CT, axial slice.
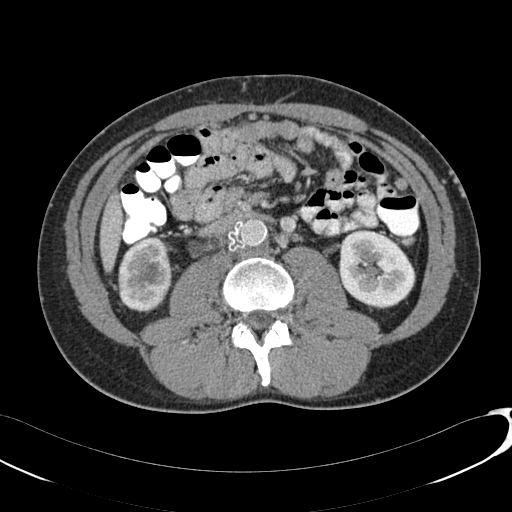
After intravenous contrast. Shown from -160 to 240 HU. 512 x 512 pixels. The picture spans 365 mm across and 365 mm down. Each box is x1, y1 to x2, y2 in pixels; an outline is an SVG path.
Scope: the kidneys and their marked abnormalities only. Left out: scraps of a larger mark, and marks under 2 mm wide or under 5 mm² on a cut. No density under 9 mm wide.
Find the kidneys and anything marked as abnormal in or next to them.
Right kidney tissue: x1=116 y1=236 x2=173 y2=312; the slice crosses its lower pole. Left kidney tissue: x1=337 y1=228 x2=417 y2=309, at the level of its lower pole.
No focal abnormality is marked in either kidney on this image.